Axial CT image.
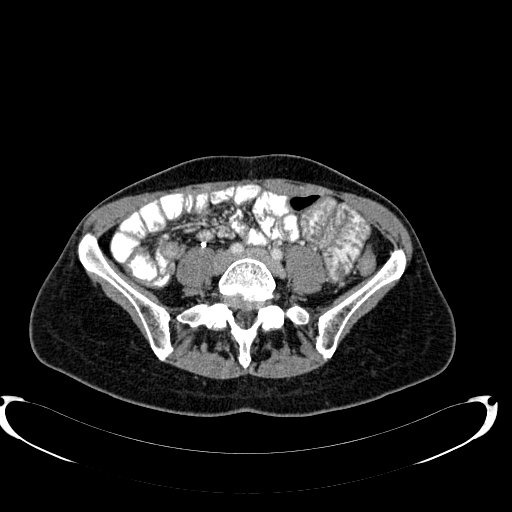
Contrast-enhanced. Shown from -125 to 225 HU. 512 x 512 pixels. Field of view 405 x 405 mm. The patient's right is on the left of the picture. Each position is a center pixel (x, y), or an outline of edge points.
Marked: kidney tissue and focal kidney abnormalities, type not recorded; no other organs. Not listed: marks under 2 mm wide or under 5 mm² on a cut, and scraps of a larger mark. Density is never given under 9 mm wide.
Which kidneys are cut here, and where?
This slice is about 5 cm below the level of the kidney and shows no kidney.
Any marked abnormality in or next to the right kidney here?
No.
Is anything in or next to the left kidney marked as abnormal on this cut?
No.